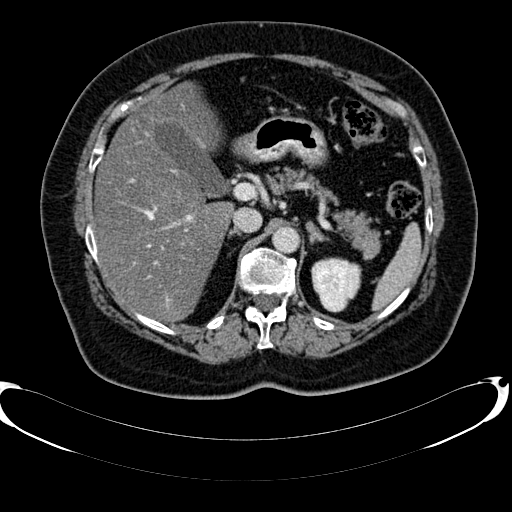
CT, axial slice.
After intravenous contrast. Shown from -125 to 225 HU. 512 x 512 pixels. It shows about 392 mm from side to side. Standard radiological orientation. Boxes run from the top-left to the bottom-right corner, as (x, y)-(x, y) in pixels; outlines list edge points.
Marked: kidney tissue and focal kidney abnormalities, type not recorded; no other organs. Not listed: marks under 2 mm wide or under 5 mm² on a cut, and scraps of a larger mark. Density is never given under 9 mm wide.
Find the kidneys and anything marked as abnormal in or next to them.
The right kidney is not seen on this cut. Left kidney tissue: (310, 257)-(364, 314); the slice crosses its upper third.
The left kidney shows no marked lesion here.